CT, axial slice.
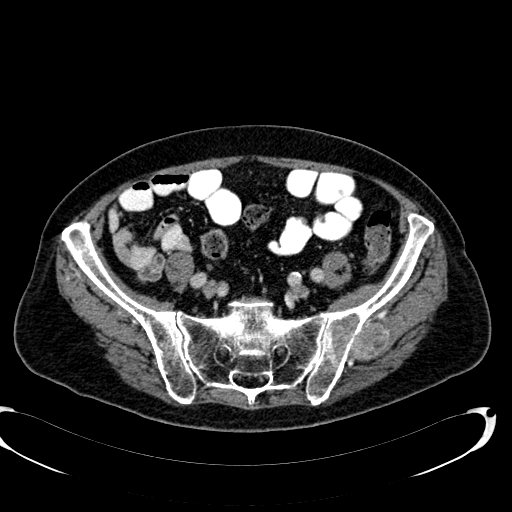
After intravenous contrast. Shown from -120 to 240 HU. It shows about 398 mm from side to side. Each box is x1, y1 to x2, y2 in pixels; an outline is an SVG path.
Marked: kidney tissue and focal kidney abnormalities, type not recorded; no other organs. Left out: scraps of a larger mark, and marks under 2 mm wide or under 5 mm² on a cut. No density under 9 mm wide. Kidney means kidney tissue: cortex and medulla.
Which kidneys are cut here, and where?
The slice lies below the level of the kidneys, by about 10 cm; no kidney tissue is cut.
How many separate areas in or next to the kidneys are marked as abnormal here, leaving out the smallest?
None.